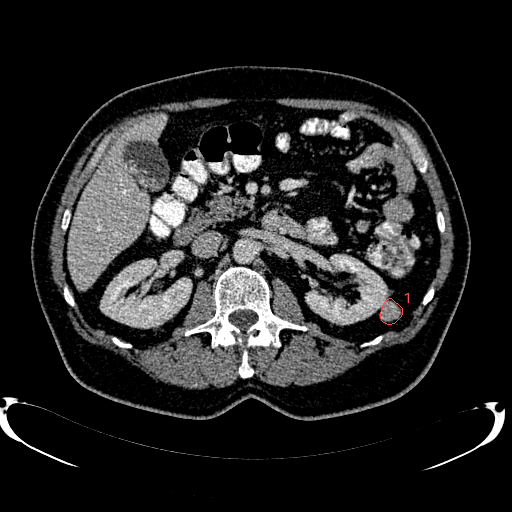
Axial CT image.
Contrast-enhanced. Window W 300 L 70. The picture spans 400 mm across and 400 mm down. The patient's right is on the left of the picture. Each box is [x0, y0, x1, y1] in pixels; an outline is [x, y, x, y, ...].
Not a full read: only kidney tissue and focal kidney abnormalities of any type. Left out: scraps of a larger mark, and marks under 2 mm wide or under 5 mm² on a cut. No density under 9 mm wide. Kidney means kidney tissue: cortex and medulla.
Right kidney [98, 256, 194, 329], cut through its interpolar region. Left kidney tissue: outline [336, 254, 345, 254, 361, 261, 368, 268, 375, 271, 380, 276, 387, 288, 388, 299, 385, 305, 378, 313, 366, 319, 363, 322, 357, 322, 355, 324, 349, 325, 338, 325, 330, 323, 322, 316, 316, 314, 306, 302, 306, 293, 311, 291, 315, 291, 321, 294, 322, 296, 332, 298, 335, 301, 346, 301, 348, 305, 349, 303, 352, 304, 361, 295, 360, 286, 357, 283, 356, 277, 353, 274, 348, 273, 347, 271, 340, 271, 334, 268, 332, 264, 332, 257]; the slice crosses its interpolar region.
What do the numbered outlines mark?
1. 18 mm abnormality of the left kidney, lateral part, attenuation near 85 HU.